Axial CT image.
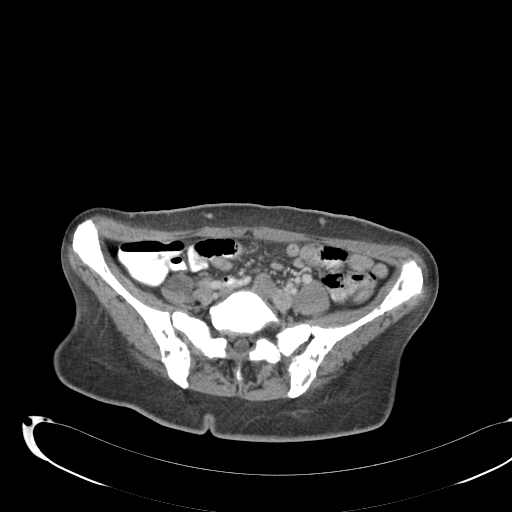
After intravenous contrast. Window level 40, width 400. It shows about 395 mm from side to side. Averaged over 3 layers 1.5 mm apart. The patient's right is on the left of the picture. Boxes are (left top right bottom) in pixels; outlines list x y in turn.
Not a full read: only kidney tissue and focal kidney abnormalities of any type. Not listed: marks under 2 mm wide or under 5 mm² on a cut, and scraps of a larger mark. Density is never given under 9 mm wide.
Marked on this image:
This slice is roughly 3 cm below the level of the kidneys and shows no kidney.